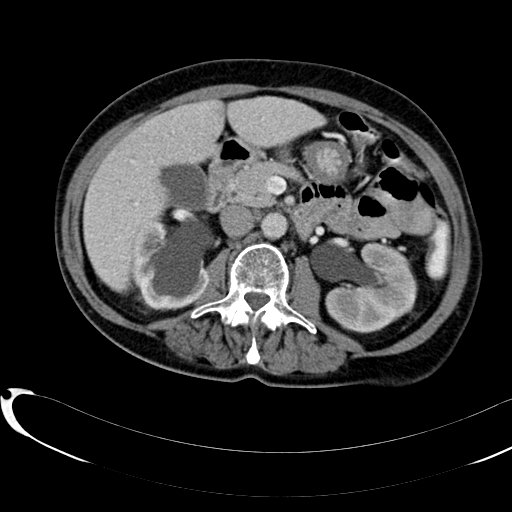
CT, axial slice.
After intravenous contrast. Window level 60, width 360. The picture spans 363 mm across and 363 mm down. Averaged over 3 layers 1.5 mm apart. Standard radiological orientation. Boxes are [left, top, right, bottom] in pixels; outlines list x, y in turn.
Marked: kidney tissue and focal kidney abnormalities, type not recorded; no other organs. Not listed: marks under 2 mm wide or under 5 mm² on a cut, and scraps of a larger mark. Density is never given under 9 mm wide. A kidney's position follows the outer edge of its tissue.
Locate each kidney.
Right kidney tissue: [132, 222, 210, 310]. Left kidney tissue: [324, 241, 418, 335], at the level of its middle third.
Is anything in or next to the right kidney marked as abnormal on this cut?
No. No focal abnormality is marked in the right kidney on this image.
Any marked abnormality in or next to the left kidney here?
No. No focal abnormality is marked in the left kidney on this image.